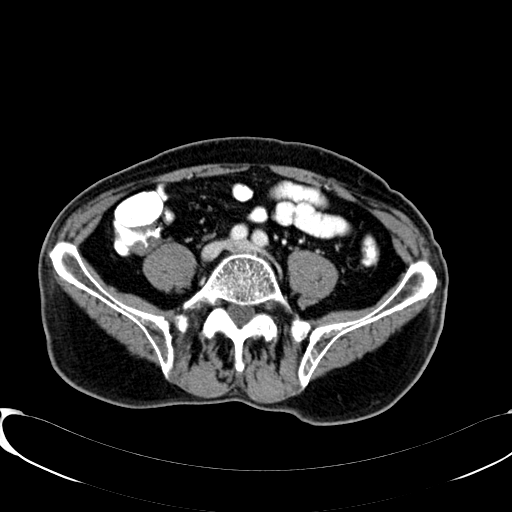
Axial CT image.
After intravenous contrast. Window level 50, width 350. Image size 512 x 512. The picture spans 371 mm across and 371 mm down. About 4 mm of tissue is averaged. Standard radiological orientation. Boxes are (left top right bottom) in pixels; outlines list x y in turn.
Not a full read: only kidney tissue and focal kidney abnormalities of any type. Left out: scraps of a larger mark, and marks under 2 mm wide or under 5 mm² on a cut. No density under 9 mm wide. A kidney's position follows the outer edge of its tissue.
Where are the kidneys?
This slice is roughly 6 cm below the level of the kidneys and shows no kidney.
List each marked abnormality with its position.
None.